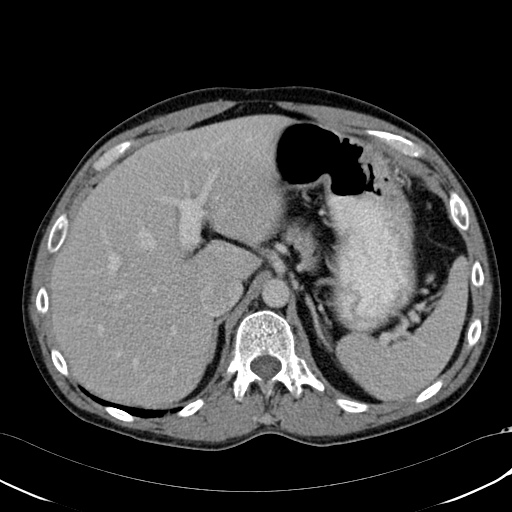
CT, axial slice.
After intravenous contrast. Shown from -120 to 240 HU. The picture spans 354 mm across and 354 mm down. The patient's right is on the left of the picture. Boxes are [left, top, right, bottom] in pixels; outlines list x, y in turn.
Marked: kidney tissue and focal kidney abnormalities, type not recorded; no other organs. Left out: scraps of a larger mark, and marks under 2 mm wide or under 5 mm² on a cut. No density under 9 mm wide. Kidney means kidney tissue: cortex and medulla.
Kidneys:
The slice lies above the level of the kidneys, by less than 3 cm; no kidney tissue is cut.